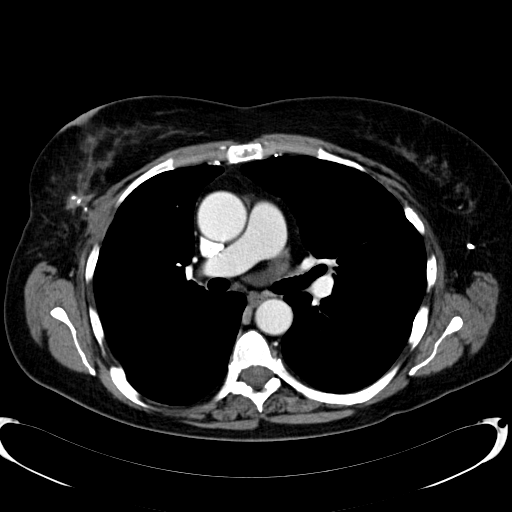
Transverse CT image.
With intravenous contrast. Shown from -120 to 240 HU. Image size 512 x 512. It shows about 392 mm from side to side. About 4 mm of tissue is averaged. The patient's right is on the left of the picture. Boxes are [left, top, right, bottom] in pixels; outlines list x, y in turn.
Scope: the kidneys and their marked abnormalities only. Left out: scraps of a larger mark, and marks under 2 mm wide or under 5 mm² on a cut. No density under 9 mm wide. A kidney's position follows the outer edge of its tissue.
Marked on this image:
No kidney is on this slice, which lies roughly 17 cm above the level of the kidneys.